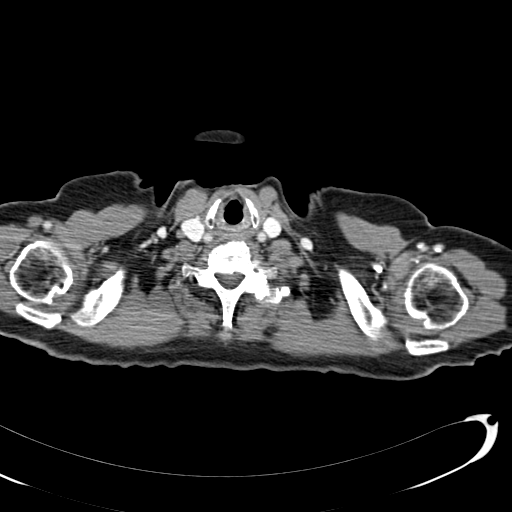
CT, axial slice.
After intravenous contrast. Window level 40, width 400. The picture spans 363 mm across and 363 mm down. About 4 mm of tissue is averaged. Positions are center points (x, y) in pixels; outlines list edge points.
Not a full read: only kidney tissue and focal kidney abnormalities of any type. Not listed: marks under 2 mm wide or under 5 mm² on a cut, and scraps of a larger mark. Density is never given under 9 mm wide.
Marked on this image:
This slice is about 27 cm above the level of the kidneys and shows no kidney.